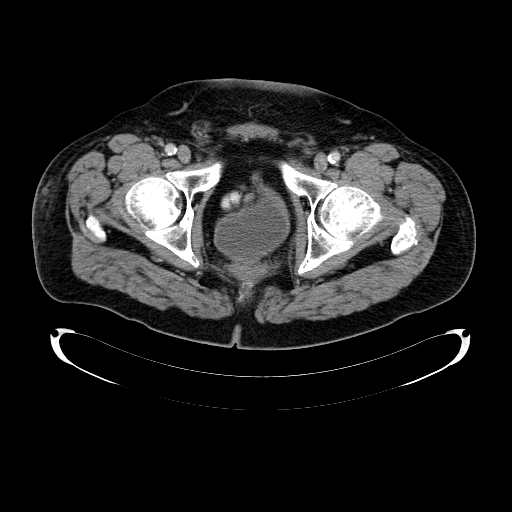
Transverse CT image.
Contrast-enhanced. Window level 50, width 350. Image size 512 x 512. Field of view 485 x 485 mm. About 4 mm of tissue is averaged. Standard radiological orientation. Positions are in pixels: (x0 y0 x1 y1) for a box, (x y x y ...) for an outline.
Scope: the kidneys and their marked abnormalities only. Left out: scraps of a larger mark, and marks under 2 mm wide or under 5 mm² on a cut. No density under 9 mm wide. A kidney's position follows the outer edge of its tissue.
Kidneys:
No kidney is on this slice, which lies about 16 cm below the level of the kidneys.